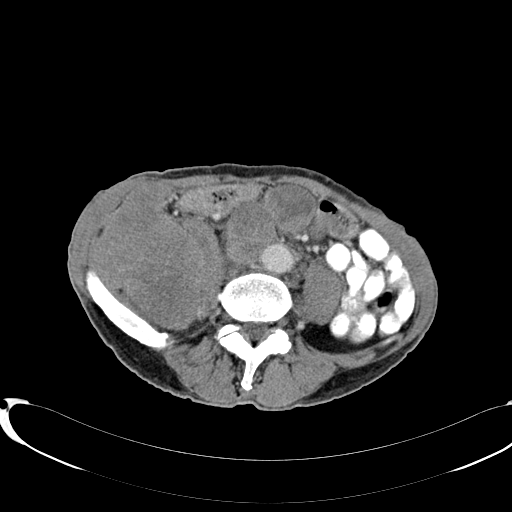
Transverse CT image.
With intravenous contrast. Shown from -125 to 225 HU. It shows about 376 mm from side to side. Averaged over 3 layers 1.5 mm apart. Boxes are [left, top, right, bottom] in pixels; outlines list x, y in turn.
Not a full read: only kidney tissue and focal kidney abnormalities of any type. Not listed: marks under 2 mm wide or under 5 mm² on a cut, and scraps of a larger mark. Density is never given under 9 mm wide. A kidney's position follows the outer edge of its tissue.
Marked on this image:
The slice lies below the level of the kidneys, by about 4 cm; no kidney tissue is cut.